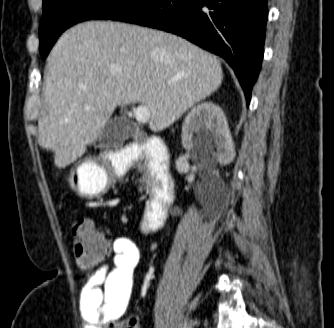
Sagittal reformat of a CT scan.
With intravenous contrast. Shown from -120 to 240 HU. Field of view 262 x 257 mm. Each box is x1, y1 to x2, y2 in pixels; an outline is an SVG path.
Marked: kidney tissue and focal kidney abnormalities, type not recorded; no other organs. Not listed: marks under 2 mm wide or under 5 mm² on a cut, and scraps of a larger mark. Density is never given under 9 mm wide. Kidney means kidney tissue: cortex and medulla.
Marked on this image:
Right kidney tissue: outline M204 100H209L211 103H215L220 107L226 117L228 131L236 147L234 159L229 165H221L215 157V154L213 153L217 149L213 144L216 142L214 141V132L212 130H204L197 138L194 143L195 145L191 149H187L182 145V125L184 123V119L191 109L202 103Z.
No focal abnormality is marked in the right kidney on this image.